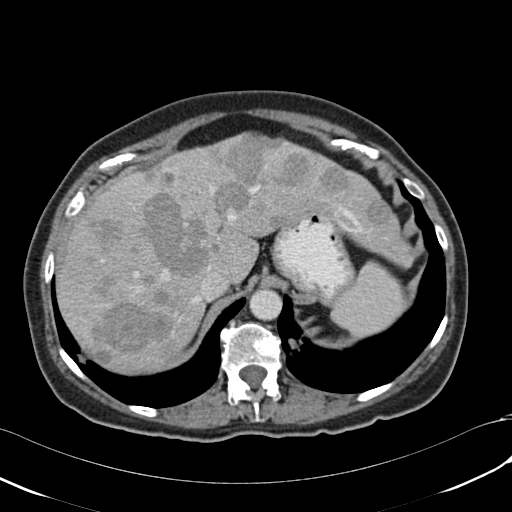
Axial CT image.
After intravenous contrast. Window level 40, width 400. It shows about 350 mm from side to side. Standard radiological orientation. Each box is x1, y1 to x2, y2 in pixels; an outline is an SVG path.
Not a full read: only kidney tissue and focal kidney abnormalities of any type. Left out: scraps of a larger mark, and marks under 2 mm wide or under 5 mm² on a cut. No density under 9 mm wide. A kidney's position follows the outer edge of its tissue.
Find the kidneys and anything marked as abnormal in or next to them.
This slice is about 3 cm above the level of the kidneys and shows no kidney.